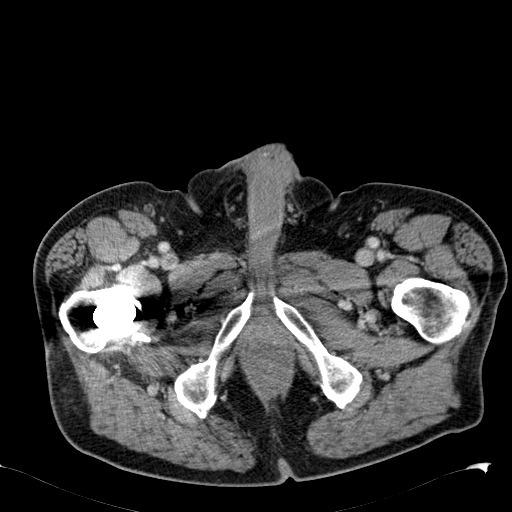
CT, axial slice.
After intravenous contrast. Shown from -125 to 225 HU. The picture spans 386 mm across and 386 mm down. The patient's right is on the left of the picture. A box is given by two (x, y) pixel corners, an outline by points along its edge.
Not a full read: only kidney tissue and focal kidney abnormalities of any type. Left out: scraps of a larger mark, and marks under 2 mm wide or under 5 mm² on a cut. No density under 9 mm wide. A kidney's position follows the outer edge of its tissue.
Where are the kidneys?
No kidney is on this slice, which lies about 19 cm below the level of the kidney.
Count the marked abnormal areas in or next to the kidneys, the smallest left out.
None.